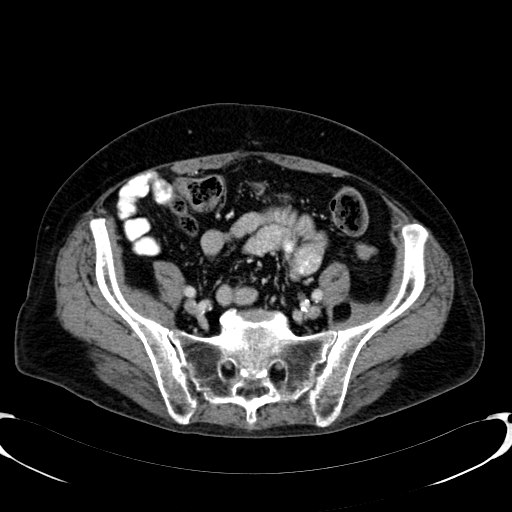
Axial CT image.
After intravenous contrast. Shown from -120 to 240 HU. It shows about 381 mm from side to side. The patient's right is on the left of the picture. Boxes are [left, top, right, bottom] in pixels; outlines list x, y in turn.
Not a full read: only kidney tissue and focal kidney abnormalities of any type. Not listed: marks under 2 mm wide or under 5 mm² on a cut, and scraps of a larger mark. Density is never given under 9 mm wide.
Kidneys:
This slice is roughly 5 cm below the level of the kidney and shows no kidney.